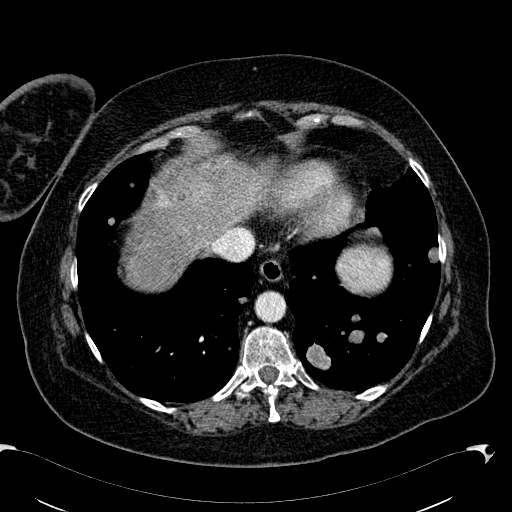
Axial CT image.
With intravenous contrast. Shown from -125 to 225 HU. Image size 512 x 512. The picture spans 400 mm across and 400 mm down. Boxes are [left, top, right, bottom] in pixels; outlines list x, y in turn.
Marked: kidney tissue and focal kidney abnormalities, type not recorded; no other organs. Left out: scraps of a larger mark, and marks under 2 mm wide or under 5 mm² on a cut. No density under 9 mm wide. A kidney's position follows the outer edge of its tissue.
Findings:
The slice lies above the level of the kidneys, by roughly 4 cm; no kidney tissue is cut.